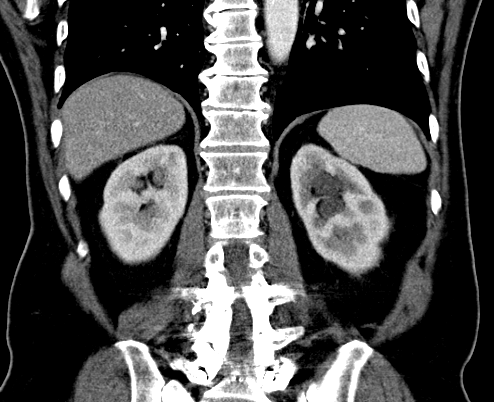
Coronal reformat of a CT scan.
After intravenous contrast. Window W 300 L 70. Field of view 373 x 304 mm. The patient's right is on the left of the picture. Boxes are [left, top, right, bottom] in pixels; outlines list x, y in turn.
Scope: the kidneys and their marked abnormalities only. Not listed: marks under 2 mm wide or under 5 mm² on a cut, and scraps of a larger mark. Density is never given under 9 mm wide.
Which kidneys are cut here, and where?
Right kidney tissue: [97, 143, 190, 265]. Left kidney [289, 142, 391, 275].
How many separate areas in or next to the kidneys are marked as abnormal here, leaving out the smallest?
None to list on this cut.
No focal abnormality is recorded in the right kidney on this cut.